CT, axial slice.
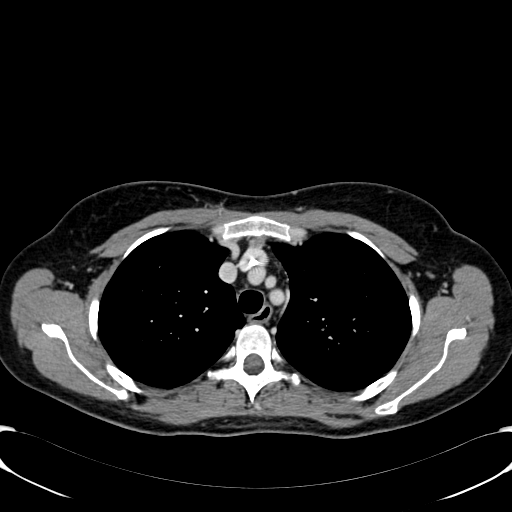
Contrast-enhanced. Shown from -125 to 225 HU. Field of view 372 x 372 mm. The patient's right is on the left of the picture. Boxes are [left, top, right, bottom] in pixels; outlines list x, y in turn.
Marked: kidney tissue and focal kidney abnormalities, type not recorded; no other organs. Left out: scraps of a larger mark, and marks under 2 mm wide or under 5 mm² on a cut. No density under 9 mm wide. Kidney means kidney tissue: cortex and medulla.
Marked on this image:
The slice lies above the level of the kidneys, by about 16 cm; no kidney tissue is cut.